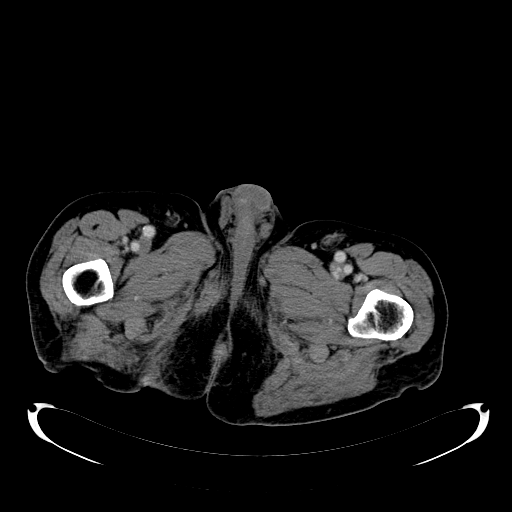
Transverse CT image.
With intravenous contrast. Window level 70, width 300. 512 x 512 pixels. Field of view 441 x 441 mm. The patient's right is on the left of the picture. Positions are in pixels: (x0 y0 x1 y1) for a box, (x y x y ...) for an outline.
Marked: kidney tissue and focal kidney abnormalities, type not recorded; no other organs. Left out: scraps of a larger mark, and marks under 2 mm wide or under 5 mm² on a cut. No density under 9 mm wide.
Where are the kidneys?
No kidney is on this slice, which lies roughly 21 cm below the level of the kidneys.
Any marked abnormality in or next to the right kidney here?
No.
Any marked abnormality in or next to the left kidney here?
No.